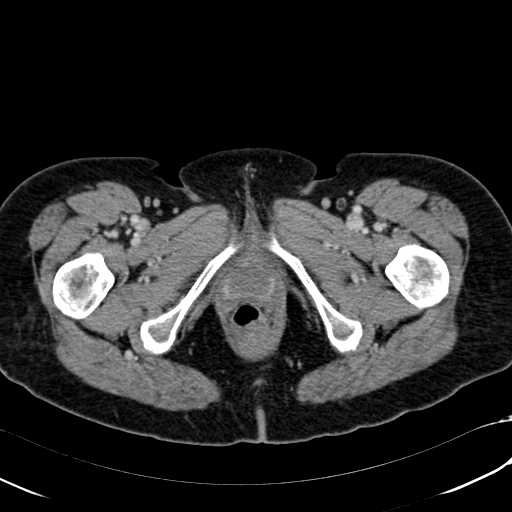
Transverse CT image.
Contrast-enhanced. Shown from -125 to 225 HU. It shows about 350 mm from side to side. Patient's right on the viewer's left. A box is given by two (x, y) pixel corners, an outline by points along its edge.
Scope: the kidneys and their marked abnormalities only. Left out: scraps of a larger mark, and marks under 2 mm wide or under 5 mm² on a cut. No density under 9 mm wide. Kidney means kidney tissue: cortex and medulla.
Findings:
This slice is roughly 20 cm below the level of the kidneys and shows no kidney.